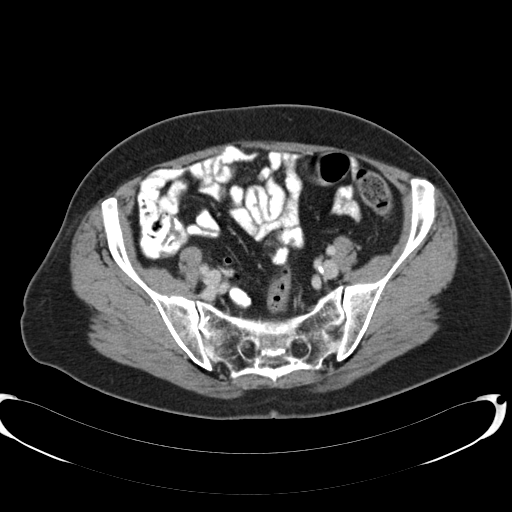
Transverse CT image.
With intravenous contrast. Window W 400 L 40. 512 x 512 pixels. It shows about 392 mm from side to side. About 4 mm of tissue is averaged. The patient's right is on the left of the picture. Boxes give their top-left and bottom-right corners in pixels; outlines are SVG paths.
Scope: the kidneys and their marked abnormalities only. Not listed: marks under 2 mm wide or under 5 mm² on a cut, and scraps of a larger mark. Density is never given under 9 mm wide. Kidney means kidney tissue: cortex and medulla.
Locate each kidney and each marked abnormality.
No kidney is on this slice, which lies roughly 8 cm below the level of the kidneys.